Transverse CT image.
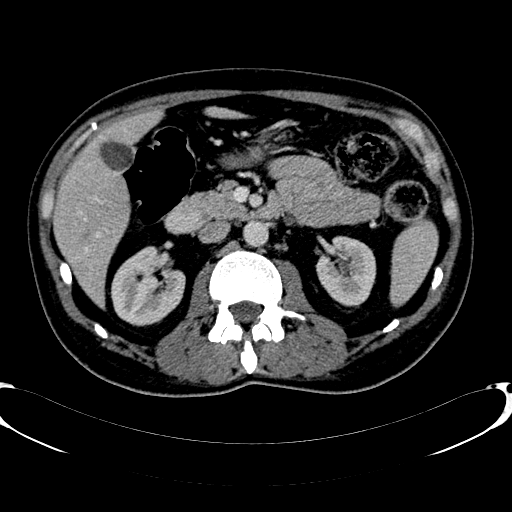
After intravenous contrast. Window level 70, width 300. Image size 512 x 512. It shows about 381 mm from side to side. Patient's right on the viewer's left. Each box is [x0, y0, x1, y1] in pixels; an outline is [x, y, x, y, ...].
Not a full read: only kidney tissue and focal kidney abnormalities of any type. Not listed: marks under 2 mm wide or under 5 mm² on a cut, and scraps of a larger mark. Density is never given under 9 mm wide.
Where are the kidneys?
The right renal parenchyma is at [109, 244, 187, 327], cut through its middle third. Left kidney [314, 234, 378, 308].
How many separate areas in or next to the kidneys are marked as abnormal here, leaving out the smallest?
None.
No focal abnormality is recorded in either kidney on this cut.